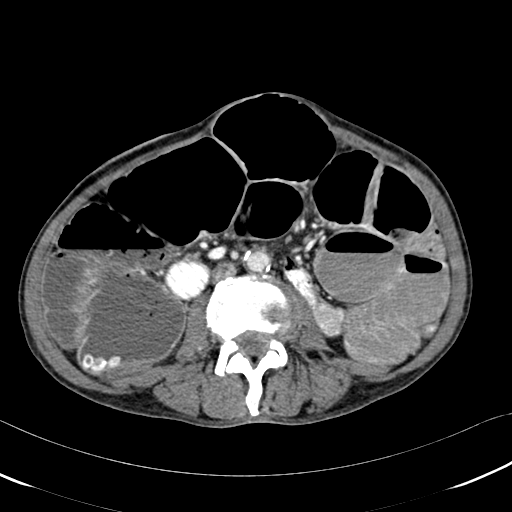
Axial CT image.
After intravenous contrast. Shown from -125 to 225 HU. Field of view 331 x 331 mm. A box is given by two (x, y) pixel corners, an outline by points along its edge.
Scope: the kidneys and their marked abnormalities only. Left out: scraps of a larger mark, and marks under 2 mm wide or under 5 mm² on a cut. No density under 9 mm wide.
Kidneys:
The slice lies below the level of the kidneys, by less than 3 cm; no kidney tissue is cut.